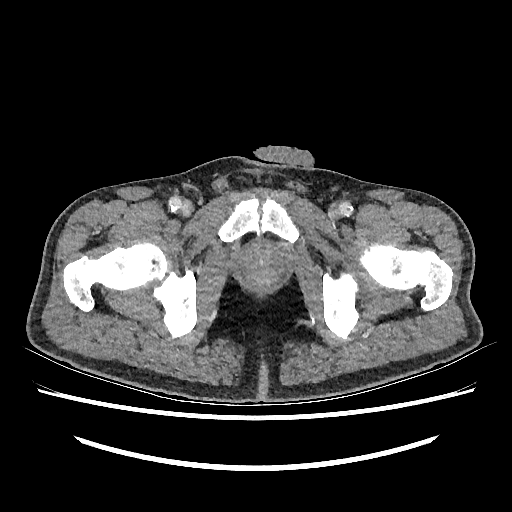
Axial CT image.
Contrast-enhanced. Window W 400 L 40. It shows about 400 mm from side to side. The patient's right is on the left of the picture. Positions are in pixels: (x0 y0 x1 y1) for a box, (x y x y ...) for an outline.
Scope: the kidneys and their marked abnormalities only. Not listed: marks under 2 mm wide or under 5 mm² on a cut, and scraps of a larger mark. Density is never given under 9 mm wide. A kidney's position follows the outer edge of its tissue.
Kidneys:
No kidney is on this slice, which lies about 19 cm below the level of the kidneys.